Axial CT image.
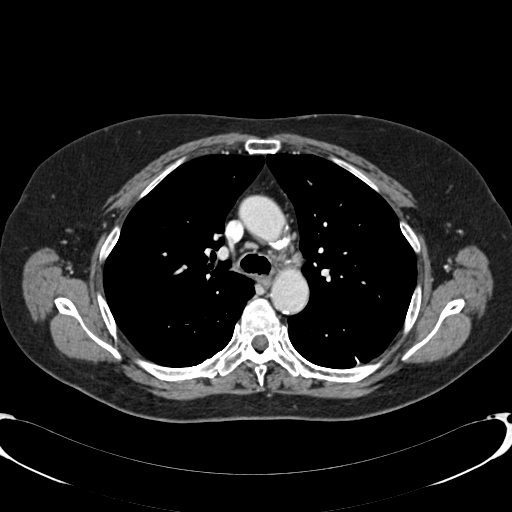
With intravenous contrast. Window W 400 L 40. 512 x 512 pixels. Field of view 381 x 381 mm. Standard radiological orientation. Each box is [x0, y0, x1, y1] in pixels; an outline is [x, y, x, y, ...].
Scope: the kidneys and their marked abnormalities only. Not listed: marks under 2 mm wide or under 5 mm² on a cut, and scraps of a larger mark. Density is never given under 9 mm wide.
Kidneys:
No kidney is on this slice, which lies roughly 17 cm above the level of the kidney.